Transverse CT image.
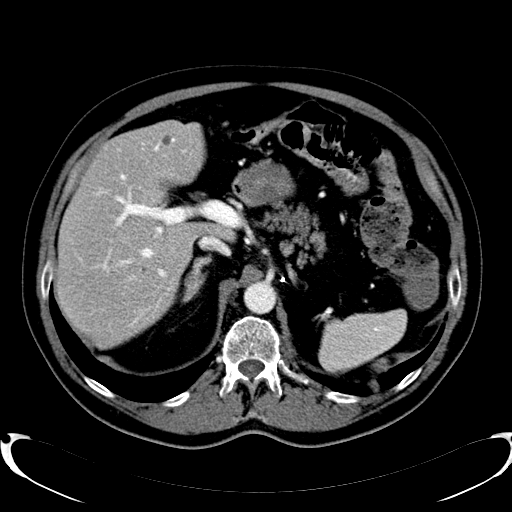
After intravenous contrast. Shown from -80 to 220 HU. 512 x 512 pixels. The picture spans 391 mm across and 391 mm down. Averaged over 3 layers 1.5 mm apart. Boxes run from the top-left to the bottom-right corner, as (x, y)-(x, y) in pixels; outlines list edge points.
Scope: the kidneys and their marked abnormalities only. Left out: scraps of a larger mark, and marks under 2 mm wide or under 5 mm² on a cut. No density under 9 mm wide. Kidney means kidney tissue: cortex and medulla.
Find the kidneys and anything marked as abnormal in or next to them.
This slice is less than 3 cm above the level of the kidney and shows no kidney.